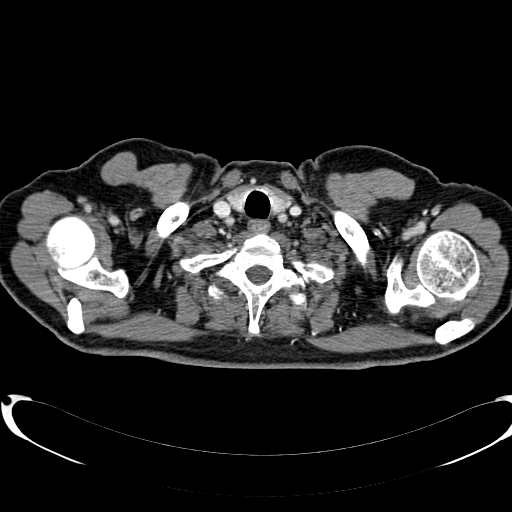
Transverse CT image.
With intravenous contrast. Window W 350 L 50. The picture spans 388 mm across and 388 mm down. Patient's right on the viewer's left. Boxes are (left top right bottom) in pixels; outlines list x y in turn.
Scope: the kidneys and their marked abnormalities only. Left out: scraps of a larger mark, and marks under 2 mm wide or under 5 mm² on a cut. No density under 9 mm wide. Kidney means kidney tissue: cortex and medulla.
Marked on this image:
The slice lies above the level of the kidneys, by roughly 30 cm; no kidney tissue is cut.